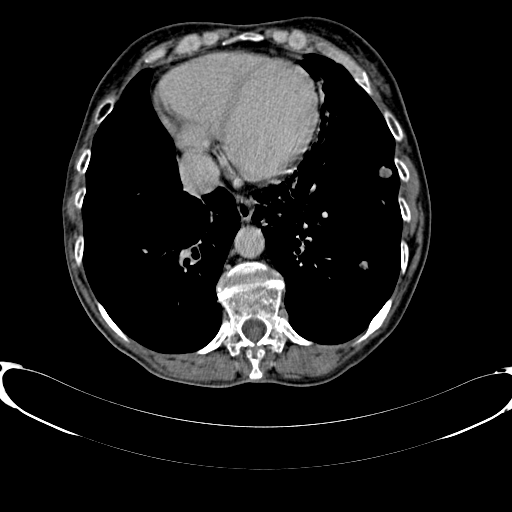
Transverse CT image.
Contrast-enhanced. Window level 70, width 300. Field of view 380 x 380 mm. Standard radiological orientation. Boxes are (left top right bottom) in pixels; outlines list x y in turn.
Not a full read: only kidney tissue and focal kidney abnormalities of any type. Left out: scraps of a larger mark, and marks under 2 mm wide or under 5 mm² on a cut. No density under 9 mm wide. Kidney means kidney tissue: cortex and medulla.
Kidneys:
The slice lies above the level of the kidneys, by roughly 3 cm; no kidney tissue is cut.